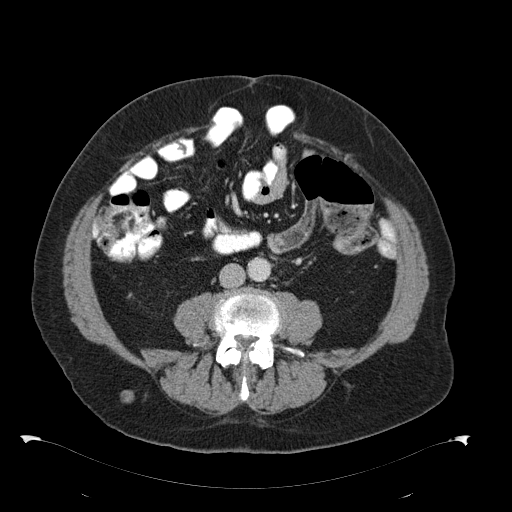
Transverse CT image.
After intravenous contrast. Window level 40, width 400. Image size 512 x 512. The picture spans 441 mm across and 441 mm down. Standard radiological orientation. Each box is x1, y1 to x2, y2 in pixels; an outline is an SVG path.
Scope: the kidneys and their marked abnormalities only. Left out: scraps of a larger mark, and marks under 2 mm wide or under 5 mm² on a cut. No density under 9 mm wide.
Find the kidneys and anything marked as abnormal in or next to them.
The slice lies below the level of the kidneys, by roughly 3 cm; no kidney tissue is cut.